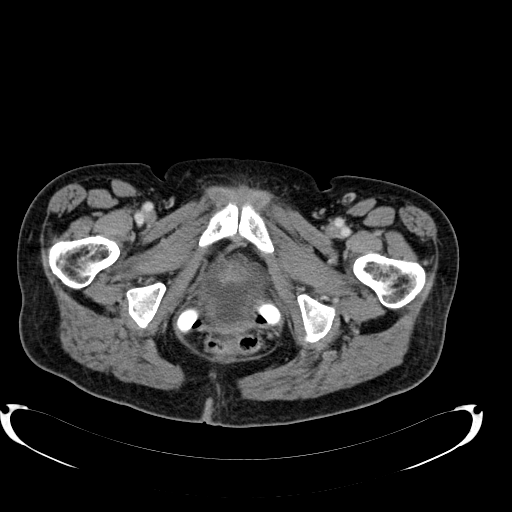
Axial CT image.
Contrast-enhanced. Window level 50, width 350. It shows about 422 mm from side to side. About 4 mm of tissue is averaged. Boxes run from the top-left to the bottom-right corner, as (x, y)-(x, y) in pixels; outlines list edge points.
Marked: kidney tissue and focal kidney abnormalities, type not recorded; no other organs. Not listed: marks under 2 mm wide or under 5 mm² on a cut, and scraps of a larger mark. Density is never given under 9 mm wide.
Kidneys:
This slice is about 21 cm below the level of the kidneys and shows no kidney.